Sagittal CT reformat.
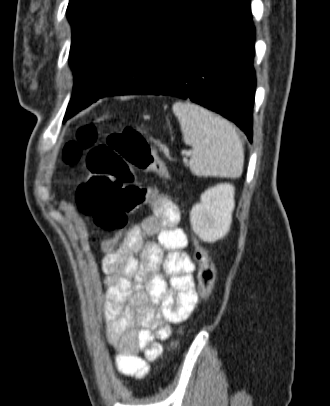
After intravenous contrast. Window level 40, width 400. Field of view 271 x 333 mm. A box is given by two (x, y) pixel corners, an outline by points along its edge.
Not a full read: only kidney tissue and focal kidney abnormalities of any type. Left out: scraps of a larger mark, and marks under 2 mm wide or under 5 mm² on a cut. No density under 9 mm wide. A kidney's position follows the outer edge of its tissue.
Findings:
The left renal parenchyma is at (188, 181)-(237, 245).
No focal abnormality is marked in the left kidney on this image.